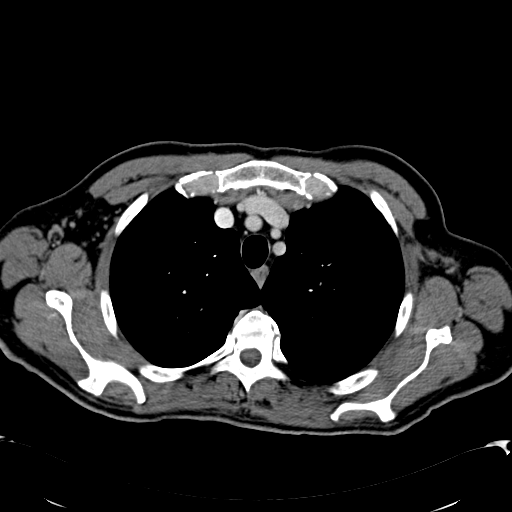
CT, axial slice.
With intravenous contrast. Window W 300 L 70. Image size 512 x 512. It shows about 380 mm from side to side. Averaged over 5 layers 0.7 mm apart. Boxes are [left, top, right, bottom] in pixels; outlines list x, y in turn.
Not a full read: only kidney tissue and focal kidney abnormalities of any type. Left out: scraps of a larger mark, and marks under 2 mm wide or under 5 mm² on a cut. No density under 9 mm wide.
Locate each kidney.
The slice lies above the level of the kidneys, by roughly 21 cm; no kidney tissue is cut.
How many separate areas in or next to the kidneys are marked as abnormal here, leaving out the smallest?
None.